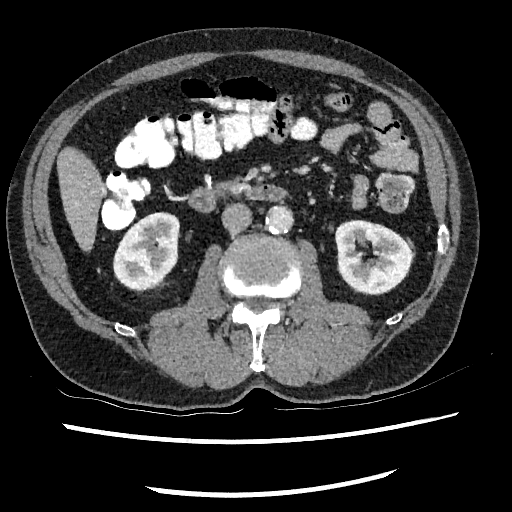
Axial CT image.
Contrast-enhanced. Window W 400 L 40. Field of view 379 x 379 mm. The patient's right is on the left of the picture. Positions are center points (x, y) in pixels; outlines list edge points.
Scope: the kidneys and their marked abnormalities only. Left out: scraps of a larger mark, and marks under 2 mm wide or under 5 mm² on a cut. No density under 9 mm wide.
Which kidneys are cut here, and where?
Right kidney tissue: outline (153, 213) (168, 213) (169, 215) (177, 217) (178, 222) (180, 223) (180, 234) (178, 235) (177, 241) (177, 261) (172, 269) (169, 271) (169, 273) (163, 279) (161, 284) (149, 289) (132, 289) (129, 286) (123, 284) (116, 277) (115, 268) (113, 267) (116, 251) (118, 250) (120, 242) (122, 241) (124, 235) (139, 220) (141, 220) (143, 217) (152, 215). Left kidney tissue: outline (351, 220) (363, 220) (365, 222) (378, 224) (379, 226) (388, 228) (389, 230) (396, 232) (408, 243) (413, 256) (407, 276) (388, 292) (381, 293) (380, 295) (374, 295) (373, 293) (359, 292) (358, 290) (354, 289) (352, 286) (347, 284) (344, 281) (342, 275) (340, 274) (338, 267) (338, 247) (336, 246) (336, 230) (338, 229) (340, 224) (350, 222).
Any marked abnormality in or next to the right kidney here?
No. No focal abnormality is marked in the right kidney on this image.
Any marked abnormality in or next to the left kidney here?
No. No lesion is recorded in the left kidney on this cut.